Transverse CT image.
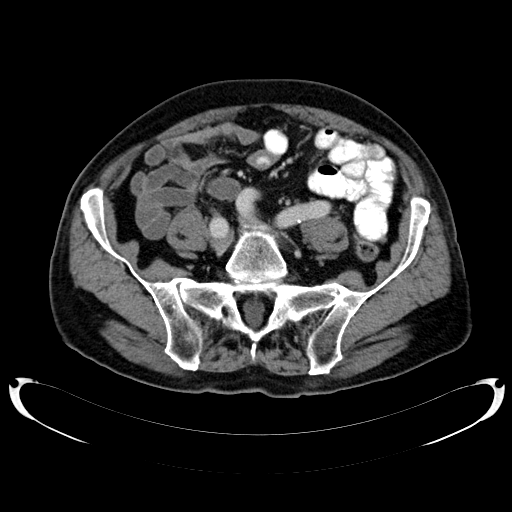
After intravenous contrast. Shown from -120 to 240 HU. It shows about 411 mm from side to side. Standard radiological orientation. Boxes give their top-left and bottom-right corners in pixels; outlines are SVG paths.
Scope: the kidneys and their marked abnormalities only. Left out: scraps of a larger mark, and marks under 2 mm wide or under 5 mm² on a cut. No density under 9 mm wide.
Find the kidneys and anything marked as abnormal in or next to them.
The slice lies below the level of the kidneys, by roughly 5 cm; no kidney tissue is cut.